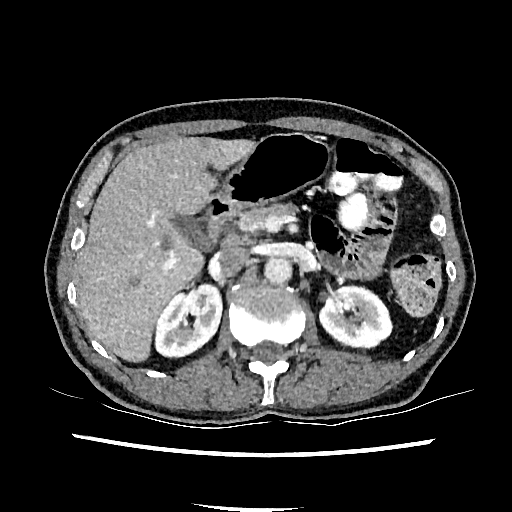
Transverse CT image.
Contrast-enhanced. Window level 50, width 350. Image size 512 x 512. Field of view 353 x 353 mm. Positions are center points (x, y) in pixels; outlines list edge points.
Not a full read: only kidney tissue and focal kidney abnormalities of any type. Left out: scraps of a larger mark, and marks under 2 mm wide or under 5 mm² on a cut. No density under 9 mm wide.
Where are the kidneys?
Right kidney tissue: outline (203, 284) (209, 284) (210, 286) (213, 286) (218, 289) (219, 295) (221, 296) (222, 316) (218, 329) (216, 330) (215, 334) (210, 337) (209, 341) (207, 341) (202, 347) (198, 348) (197, 350) (191, 352) (186, 356) (165, 357) (161, 355) (156, 350) (156, 336) (158, 318) (160, 317) (162, 310) (170, 302) (170, 300) (177, 294) (188, 294) (195, 290) (197, 287) (202, 286). Left kidney tissue: outline (345, 286) (364, 287) (365, 289) (370, 290) (372, 293) (376, 294) (383, 302) (383, 304) (386, 306) (387, 312) (389, 313) (390, 321) (392, 322) (392, 334) (388, 336) (384, 341) (382, 341) (380, 344) (378, 344) (376, 347) (358, 348) (342, 344) (323, 328) (319, 318) (319, 313) (322, 307) (324, 307) (326, 299) (332, 293) (334, 294) (336, 290).
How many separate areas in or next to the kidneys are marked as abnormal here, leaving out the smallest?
None to list on this cut.
The right kidney shows no marked abnormality here.